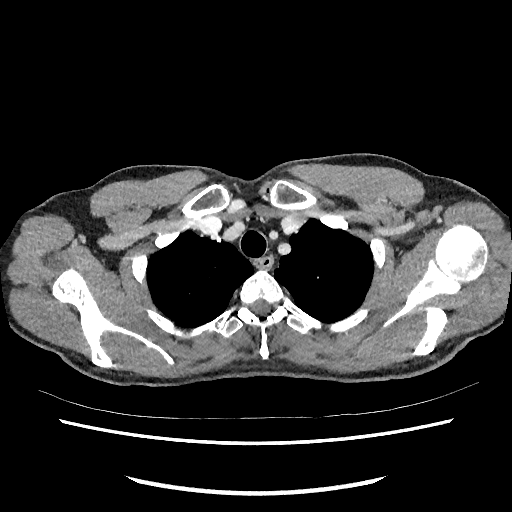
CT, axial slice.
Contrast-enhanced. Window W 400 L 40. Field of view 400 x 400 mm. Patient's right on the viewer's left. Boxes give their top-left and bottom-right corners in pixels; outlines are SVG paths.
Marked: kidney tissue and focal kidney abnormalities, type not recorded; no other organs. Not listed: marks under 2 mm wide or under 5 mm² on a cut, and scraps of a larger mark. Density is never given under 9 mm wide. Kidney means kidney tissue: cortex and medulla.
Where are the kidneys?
No kidney is on this slice, which lies roughly 26 cm above the level of the kidneys.
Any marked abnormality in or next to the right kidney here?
No.
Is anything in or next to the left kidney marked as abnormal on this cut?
No.